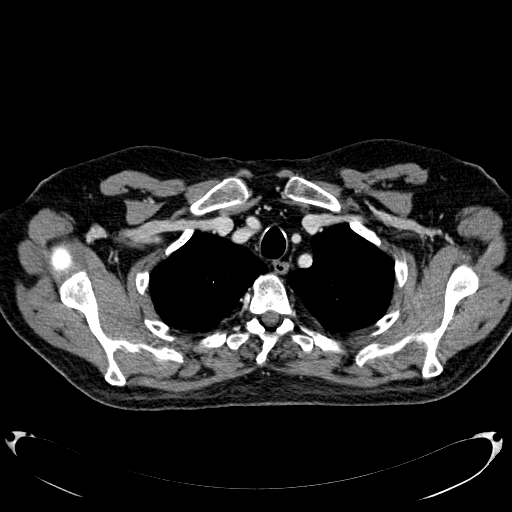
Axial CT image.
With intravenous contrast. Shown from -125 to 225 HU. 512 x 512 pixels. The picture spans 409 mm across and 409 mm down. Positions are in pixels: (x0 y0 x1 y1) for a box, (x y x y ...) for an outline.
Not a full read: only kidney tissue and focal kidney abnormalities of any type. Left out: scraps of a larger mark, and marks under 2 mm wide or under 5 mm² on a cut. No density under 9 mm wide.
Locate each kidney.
No kidney is on this slice, which lies about 22 cm above the level of the kidneys.
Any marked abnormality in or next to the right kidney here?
No.
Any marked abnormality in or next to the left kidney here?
No.